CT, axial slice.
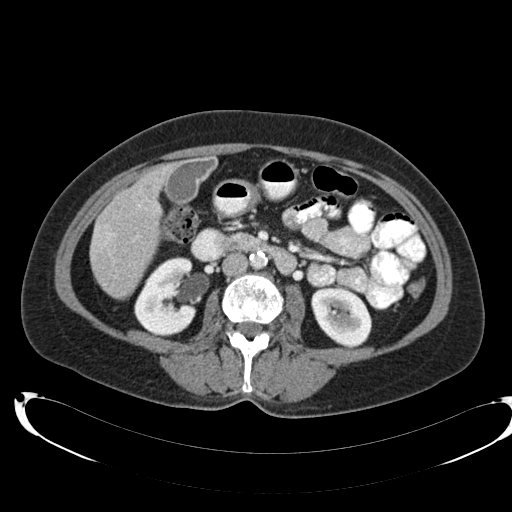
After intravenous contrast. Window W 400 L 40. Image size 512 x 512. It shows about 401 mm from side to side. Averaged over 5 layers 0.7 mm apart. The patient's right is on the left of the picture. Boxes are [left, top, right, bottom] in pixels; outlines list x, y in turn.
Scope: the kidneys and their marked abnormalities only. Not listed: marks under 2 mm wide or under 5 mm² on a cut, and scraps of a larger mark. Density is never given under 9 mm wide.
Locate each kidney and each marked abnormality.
Right kidney tissue: [133, 257, 197, 337], at the level of its mid portion. Left kidney tissue: [311, 287, 373, 347], cut through its lower pole.
No focal abnormality is marked in either kidney on this image.